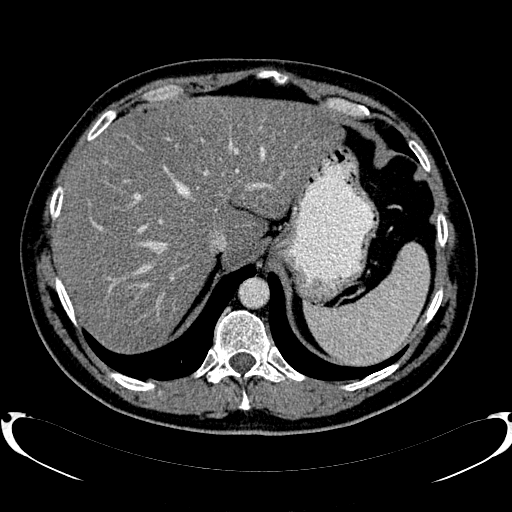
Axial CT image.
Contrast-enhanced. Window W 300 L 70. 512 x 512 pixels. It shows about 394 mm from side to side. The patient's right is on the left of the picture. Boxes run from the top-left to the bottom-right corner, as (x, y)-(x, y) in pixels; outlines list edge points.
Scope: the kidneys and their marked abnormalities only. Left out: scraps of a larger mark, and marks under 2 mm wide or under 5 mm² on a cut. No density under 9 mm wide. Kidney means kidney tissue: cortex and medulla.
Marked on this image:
The slice lies above the level of the kidneys, by about 3 cm; no kidney tissue is cut.